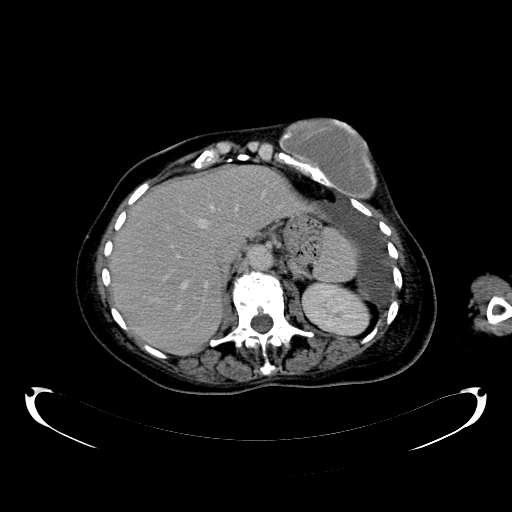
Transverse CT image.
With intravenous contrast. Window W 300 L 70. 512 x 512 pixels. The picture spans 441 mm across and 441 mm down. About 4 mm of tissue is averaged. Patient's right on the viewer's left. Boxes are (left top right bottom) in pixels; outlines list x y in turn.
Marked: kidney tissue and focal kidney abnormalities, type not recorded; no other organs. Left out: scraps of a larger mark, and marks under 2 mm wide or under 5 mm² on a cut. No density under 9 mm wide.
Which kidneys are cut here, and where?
No right kidney on this image. The left renal parenchyma is at (299 281 372 338), cut through its upper third.
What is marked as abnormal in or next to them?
None to list on this cut.